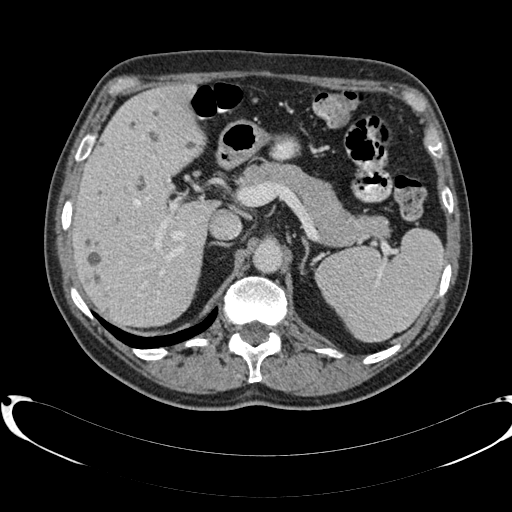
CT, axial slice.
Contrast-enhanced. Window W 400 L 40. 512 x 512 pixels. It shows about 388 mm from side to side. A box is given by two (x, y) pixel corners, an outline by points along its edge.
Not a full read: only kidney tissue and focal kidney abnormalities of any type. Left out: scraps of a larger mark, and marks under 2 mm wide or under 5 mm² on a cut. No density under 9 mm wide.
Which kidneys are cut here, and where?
The slice lies above the level of the kidneys, by less than 3 cm; no kidney tissue is cut.
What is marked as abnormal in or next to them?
None.